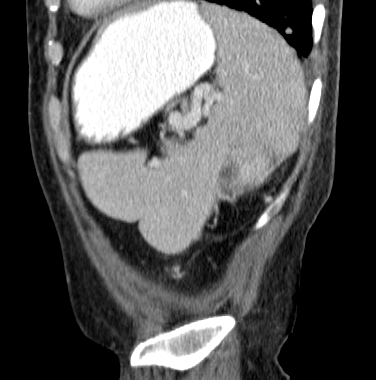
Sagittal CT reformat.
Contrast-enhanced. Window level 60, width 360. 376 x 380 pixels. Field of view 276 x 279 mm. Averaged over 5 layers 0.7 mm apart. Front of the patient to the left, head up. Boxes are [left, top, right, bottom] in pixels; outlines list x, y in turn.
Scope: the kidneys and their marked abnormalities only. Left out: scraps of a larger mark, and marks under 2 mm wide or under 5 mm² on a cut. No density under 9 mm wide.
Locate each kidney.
Left kidney tissue: [237, 147, 268, 188].
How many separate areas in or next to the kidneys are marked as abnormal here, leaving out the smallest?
None.
No abnormality is recorded in the left kidney on this cut.